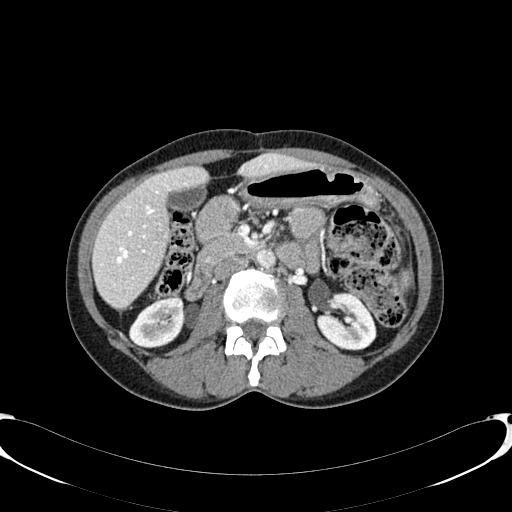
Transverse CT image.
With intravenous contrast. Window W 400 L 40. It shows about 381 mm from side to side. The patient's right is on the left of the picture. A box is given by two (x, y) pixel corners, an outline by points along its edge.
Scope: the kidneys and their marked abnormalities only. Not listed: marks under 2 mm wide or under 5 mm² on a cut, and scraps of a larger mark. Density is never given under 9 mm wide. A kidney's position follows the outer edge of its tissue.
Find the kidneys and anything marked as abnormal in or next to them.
Right kidney tissue: (127, 295)-(185, 350), cut through its lower pole. Left kidney (315, 291)-(378, 351), cut through its interpolar region.
No lesion is recorded in either kidney on this cut.